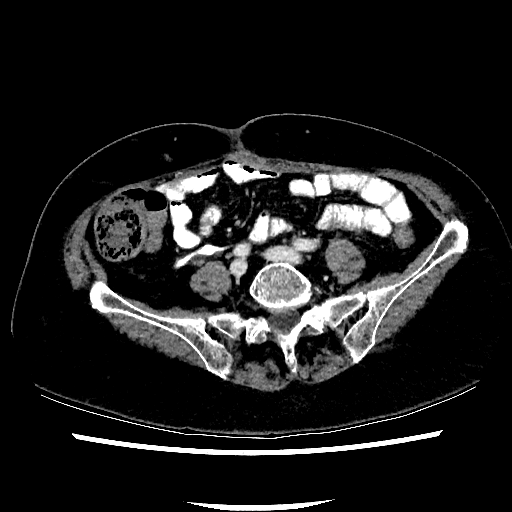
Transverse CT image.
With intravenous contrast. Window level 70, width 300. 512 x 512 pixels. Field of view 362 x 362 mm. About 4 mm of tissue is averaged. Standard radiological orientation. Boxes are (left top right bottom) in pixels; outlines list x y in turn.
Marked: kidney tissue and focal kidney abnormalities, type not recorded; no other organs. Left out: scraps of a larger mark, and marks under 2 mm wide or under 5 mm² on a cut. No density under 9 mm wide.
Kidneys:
The slice lies below the level of the kidneys, by roughly 4 cm; no kidney tissue is cut.